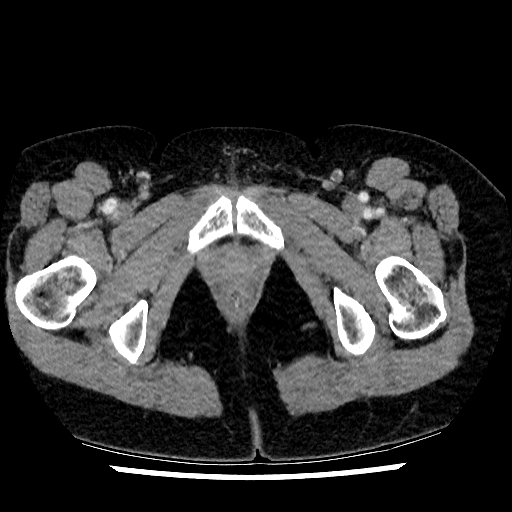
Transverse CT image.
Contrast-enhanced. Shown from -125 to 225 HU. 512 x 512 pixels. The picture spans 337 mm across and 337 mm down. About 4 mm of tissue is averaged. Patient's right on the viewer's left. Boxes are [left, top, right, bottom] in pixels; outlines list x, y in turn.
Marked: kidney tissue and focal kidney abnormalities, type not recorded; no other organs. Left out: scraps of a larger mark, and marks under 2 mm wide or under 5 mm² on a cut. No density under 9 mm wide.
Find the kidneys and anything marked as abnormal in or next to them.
No kidney is on this slice, which lies about 21 cm below the level of the kidneys.